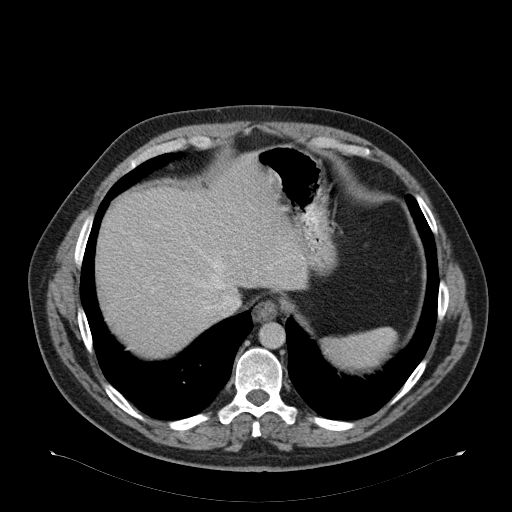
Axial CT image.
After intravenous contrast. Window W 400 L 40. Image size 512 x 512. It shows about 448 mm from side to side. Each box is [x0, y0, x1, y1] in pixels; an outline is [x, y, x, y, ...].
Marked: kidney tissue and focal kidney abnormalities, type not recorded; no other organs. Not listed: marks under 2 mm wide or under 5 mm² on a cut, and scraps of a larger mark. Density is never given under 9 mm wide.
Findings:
This slice is about 6 cm above the level of the kidneys and shows no kidney.